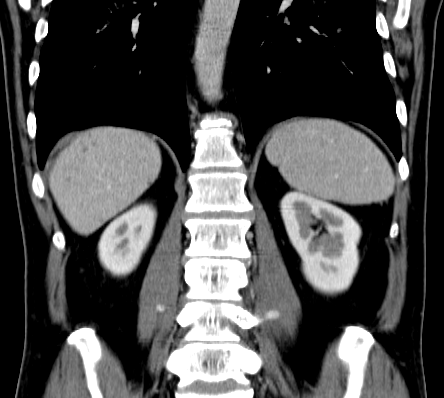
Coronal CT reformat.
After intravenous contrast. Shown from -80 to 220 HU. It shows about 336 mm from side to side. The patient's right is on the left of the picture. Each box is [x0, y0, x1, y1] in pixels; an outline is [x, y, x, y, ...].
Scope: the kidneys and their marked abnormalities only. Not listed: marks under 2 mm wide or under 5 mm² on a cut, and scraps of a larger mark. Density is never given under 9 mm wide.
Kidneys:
Right kidney tissue: [97, 204, 157, 278]. Left kidney [279, 190, 363, 296].
The right kidney shows no marked focal lesion here.